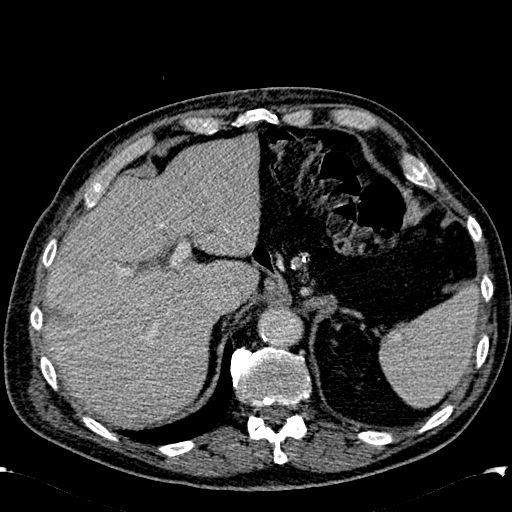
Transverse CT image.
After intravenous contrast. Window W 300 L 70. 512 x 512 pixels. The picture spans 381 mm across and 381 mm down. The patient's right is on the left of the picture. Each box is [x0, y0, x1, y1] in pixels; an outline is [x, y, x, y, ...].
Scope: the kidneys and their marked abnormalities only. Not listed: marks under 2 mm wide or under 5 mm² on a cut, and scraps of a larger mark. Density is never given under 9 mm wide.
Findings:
No kidney is on this slice, which lies less than 3 cm above the level of the kidneys.